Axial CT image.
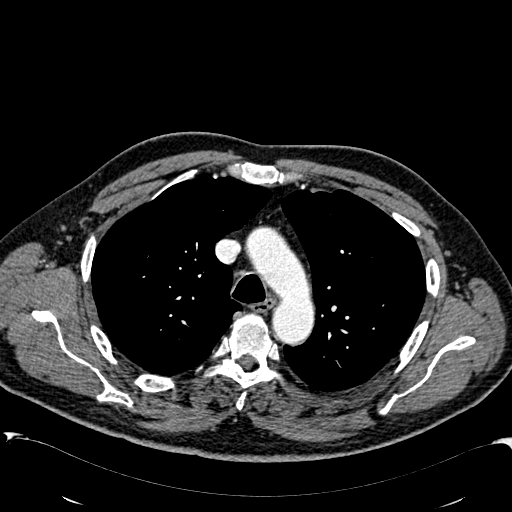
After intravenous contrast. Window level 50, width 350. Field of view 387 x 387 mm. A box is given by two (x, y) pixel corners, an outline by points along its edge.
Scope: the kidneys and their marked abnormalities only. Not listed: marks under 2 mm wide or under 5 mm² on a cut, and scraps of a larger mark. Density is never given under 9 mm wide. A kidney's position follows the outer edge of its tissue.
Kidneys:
No kidney is on this slice, which lies roughly 18 cm above the level of the kidneys.